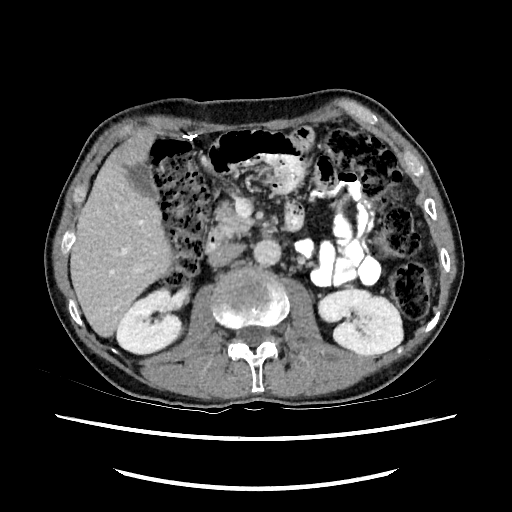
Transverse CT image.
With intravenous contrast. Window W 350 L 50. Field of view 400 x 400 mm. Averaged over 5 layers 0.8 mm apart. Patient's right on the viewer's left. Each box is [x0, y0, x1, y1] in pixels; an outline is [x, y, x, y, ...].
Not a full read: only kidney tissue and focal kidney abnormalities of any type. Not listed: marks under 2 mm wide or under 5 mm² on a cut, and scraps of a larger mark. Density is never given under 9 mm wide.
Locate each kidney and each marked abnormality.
Right kidney tissue: outline [162, 289, 166, 289, 171, 294, 171, 302, 169, 306, 161, 310, 157, 309, 155, 311, 152, 311, 146, 318, 145, 322, 149, 327, 150, 327, 159, 323, 165, 316, 178, 317, 181, 319, 182, 324, 178, 337, 169, 345, 151, 353, 137, 354, 127, 351, 129, 349, 122, 345, 120, 347, 117, 341, 118, 325, 123, 319, 125, 313, 145, 296, 149, 295, 153, 291, 158, 291], cut through its mid portion. Left kidney tissue: outline [346, 289, 359, 289, 359, 291, 366, 291, 374, 296, 381, 296, 390, 301, 394, 305, 401, 321, 402, 332, 403, 329, 403, 339, 397, 347, 389, 349, 388, 352, 383, 352, 378, 355, 364, 355, 355, 353, 337, 343, 334, 338, 334, 331, 338, 326, 344, 323, 352, 324, 359, 332, 364, 334, 368, 334, 371, 331, 371, 318, 360, 311, 354, 309, 351, 310, 350, 305, 349, 312, 343, 315, 340, 318, 340, 320, 329, 321, 321, 316, 320, 302, 330, 294, 334, 294, 336, 291].
No focal abnormality is marked in either kidney on this image.